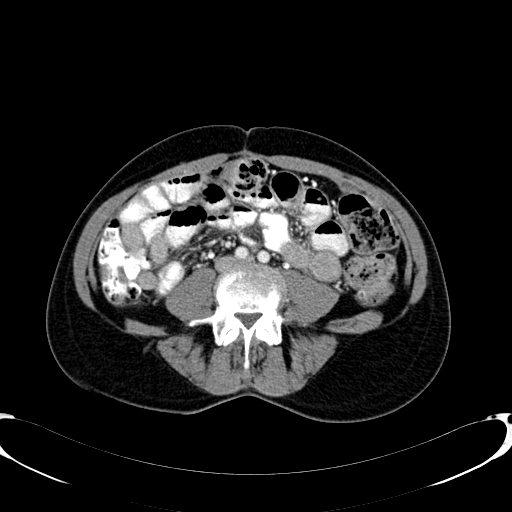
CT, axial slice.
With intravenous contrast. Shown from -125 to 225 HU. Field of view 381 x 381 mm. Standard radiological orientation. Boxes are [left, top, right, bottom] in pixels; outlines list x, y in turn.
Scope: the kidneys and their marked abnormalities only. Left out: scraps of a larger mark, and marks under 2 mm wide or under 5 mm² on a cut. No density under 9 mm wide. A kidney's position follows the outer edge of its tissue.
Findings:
The slice lies below the level of the kidneys, by about 3 cm; no kidney tissue is cut.